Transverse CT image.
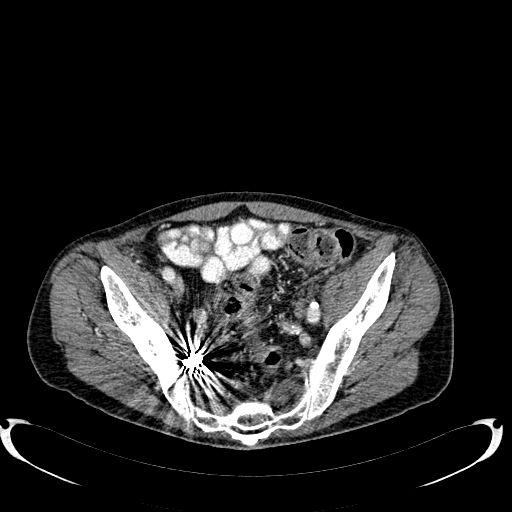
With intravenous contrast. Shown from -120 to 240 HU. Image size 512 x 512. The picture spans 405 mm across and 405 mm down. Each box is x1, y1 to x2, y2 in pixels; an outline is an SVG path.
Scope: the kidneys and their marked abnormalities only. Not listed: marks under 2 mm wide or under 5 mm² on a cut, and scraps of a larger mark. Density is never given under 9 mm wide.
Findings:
This slice is roughly 9 cm below the level of the kidney and shows no kidney.